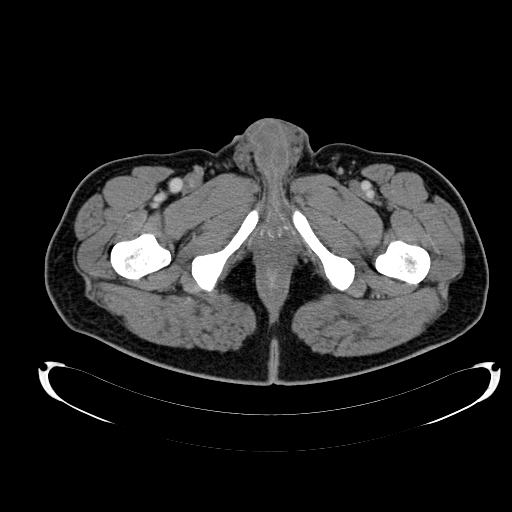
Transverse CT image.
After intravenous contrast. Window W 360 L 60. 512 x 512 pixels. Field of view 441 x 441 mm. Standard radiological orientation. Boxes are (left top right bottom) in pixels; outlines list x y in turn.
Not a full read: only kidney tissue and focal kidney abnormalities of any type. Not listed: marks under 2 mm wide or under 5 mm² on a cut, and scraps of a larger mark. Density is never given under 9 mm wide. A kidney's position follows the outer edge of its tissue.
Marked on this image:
The slice lies below the level of the kidneys, by about 22 cm; no kidney tissue is cut.